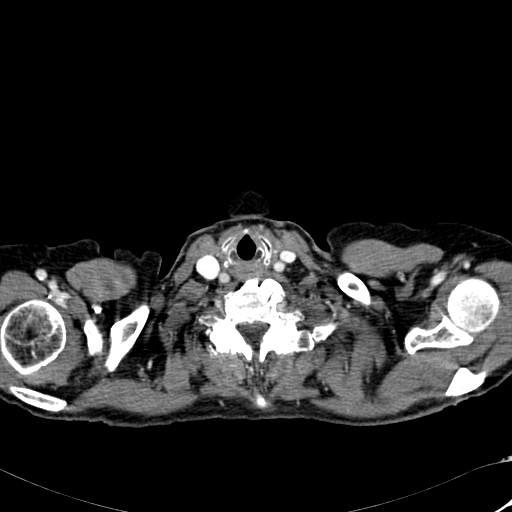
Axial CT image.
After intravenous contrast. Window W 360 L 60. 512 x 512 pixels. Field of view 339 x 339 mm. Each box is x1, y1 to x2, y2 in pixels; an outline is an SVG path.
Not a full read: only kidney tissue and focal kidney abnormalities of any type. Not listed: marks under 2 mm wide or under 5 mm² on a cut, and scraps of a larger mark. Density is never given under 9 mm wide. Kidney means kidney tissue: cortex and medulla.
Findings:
The slice lies above the level of the kidney, by about 28 cm; no kidney tissue is cut.